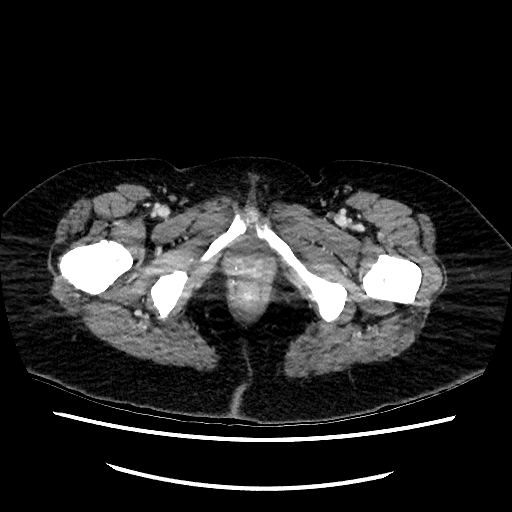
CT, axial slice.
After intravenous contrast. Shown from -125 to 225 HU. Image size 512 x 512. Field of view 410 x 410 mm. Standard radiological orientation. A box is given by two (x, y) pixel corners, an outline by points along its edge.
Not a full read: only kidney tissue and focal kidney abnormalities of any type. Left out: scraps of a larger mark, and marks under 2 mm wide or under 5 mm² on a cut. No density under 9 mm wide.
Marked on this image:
No kidney is on this slice, which lies roughly 17 cm below the level of the kidneys.